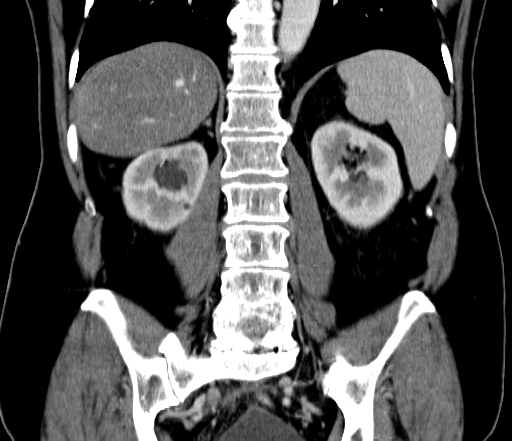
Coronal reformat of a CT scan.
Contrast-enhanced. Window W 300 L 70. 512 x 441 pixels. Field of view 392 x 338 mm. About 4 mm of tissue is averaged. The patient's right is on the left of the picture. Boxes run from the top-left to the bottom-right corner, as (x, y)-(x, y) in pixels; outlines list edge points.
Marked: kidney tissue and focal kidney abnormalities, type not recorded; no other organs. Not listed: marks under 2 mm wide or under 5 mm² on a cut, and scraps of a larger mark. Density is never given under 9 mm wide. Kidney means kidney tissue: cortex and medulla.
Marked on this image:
Right kidney tissue: outline (192, 140) (199, 141) (205, 149) (208, 157) (208, 169) (204, 184) (202, 186) (200, 195) (196, 200) (196, 203) (193, 206) (188, 203) (184, 206) (185, 209) (190, 209) (185, 221) (178, 227) (164, 233) (161, 231) (155, 231) (133, 219) (128, 214) (123, 197) (123, 179) (124, 173) (128, 166) (136, 157) (138, 157) (141, 153) (145, 151) (168, 148). Left kidney tissue: outline (335, 119) (350, 122) (361, 129) (365, 129) (370, 133) (374, 133) (384, 141) (387, 141) (391, 145) (397, 157) (398, 167) (403, 184) (402, 195) (391, 213) (379, 223) (367, 229) (354, 227) (347, 223) (330, 205) (317, 179) (312, 162) (312, 137) (320, 126).
The right kidney has a focal lesion of 0.6 x 0.4 cm, medial part, at (183, 202)-(192, 211).
No focal abnormality is marked in the left kidney on this image.